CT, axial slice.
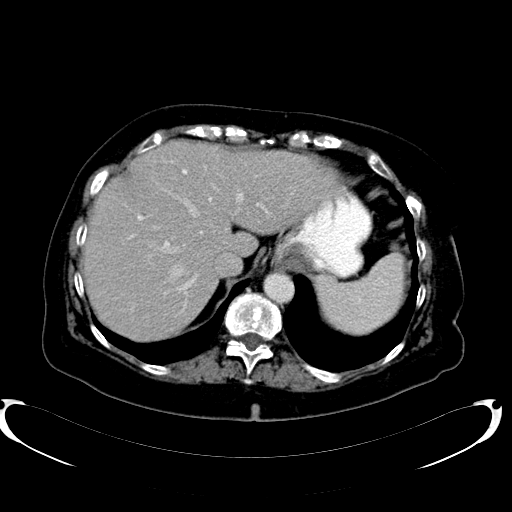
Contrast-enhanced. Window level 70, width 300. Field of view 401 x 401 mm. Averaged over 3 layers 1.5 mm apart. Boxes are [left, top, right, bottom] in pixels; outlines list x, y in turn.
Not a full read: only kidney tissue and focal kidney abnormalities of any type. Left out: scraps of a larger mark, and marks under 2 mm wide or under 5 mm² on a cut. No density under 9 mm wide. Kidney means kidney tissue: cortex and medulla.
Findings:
No kidney is on this slice, which lies less than 3 cm above the level of the kidneys.